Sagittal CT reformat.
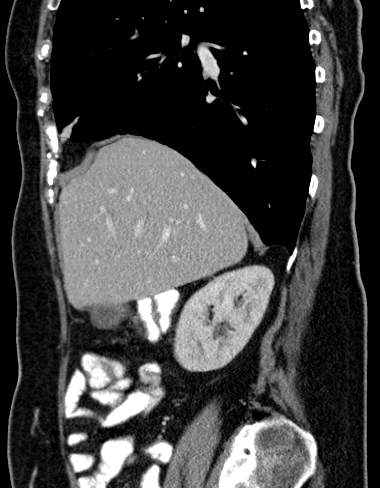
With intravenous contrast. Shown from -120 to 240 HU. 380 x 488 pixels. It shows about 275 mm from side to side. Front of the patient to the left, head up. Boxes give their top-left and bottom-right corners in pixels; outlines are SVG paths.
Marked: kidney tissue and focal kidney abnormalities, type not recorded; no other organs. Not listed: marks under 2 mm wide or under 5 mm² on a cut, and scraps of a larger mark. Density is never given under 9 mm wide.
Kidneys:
Right kidney x1=173 y1=263 x2=276 y2=374.